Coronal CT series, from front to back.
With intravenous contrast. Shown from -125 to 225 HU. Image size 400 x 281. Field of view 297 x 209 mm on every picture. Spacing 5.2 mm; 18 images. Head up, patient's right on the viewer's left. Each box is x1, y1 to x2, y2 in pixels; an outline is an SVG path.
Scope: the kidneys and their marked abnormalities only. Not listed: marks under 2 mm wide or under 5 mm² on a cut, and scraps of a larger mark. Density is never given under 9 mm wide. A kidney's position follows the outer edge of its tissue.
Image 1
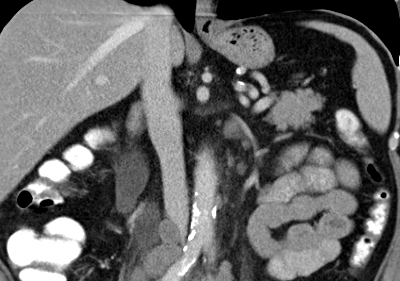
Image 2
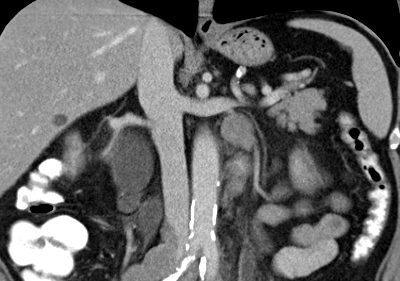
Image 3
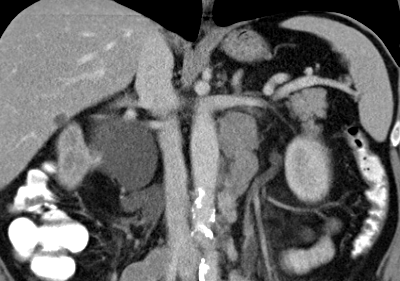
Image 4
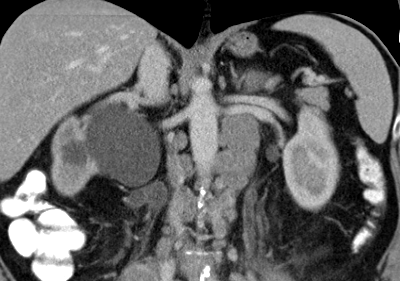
The left kidney comes into view on image 2. Right kidney: first seen on image 2. On image 3, right kidney x1=55 y1=121 x2=96 y2=191 and left kidney x1=283 y1=132 x2=332 y2=204. No focal lesion is marked on images 1 to 4.
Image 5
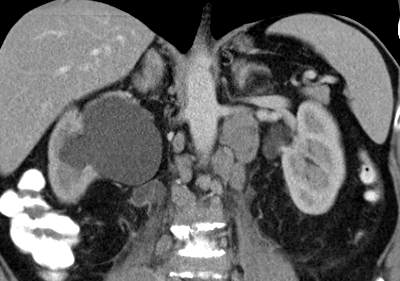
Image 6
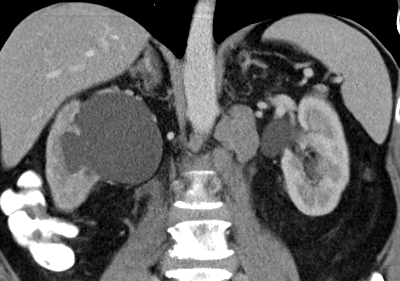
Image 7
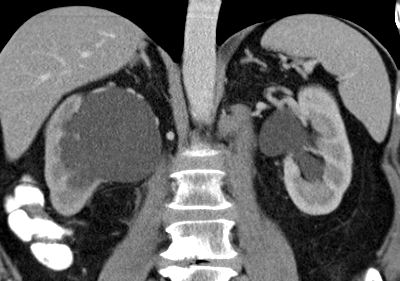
Image 7: right kidney x1=42 y1=93 x2=99 y2=218 and left kidney x1=282 y1=85 x2=355 y2=218.
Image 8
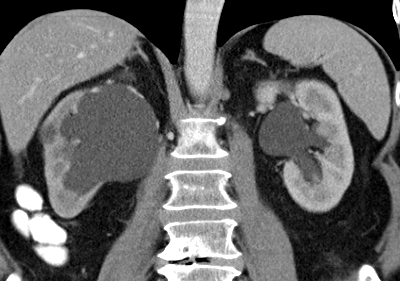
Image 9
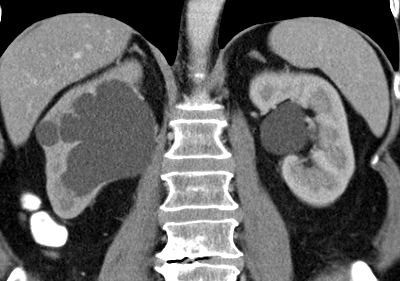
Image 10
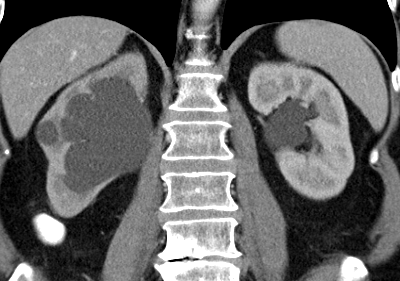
On image 10, right kidney outline M127 52H135L142 56L145 65L147 80V87L145 90L140 91L123 78L117 76L109 77L93 85L88 91L79 96L68 107L64 115L61 123V129L64 135L69 140L71 147L62 164L63 170L59 178L70 188L77 191H85L88 188L96 186L104 181L109 182L81 212L73 216L61 215L55 209L49 198L47 191V173L50 163L40 146L41 143L50 146L54 145L59 140L58 129L52 121H46L44 123L40 122L52 107L58 97L70 84L91 72L110 64L121 55Z and left kidney x1=246 y1=61 x2=357 y2=202. A focal lesion on the right continues beyond image 10.
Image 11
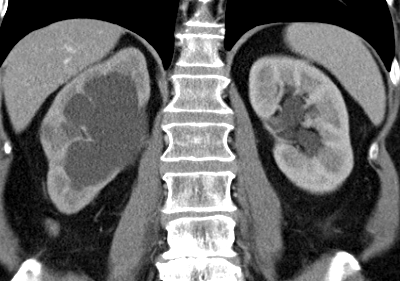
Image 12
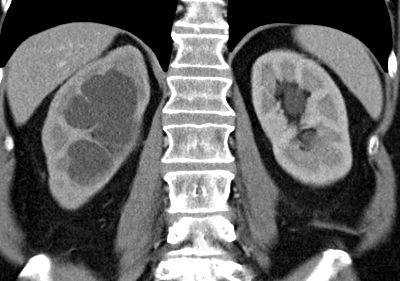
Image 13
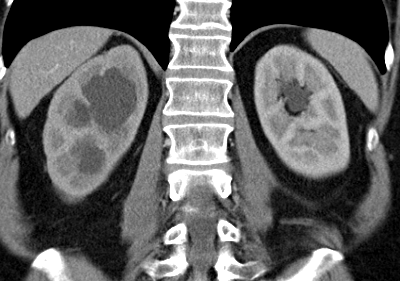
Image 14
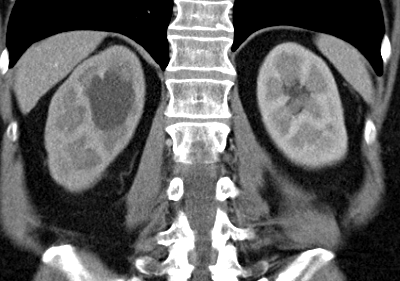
On image 12, right kidney x1=40 y1=43 x2=152 y2=210 and left kidney x1=250 y1=48 x2=354 y2=187. The right kidney has a focal lesion of 20 by 19 mm, anterolateral part, at the junction of the lower pole and mid portion, seen from image 8 to 11; on image 9 it is at outline M45 121H52L56 123L59 127L58 131L59 141L51 147L45 145H41L38 141L36 134L37 125L39 123Z; about 5 HU inside, near water density, darker than the nearby kidney tissue (about 80 HU).
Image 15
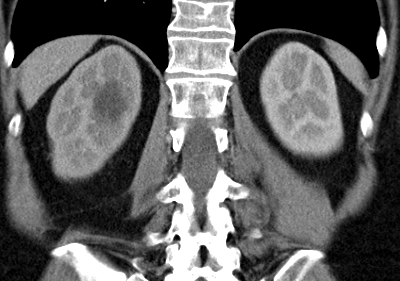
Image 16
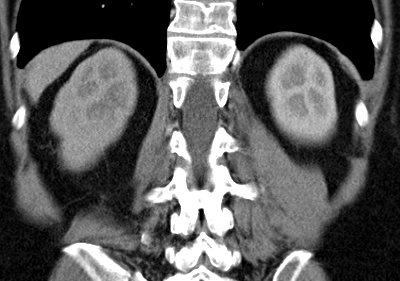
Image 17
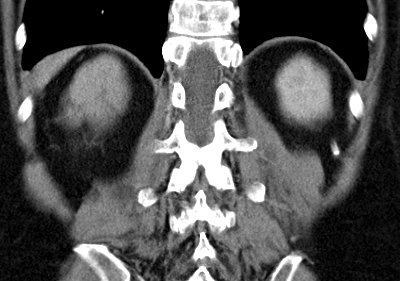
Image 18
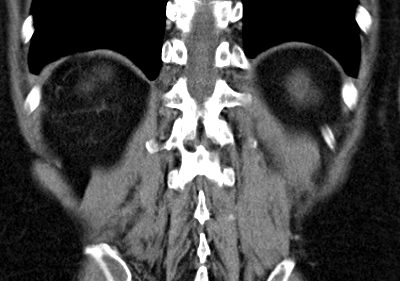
On image 15, right kidney x1=45 y1=43 x2=144 y2=179 and left kidney x1=259 y1=40 x2=345 y2=157. Images 15 to 18: no focal lesion recorded. The left kidney ends on image 17. The right kidney ends on image 17.
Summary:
Right kidney: about 14 cm long, about 190 mL of kidney tissue, one marked focal lesion.
Left kidney: about 14 cm long, about 260 mL of kidney tissue, no marked focal lesions.